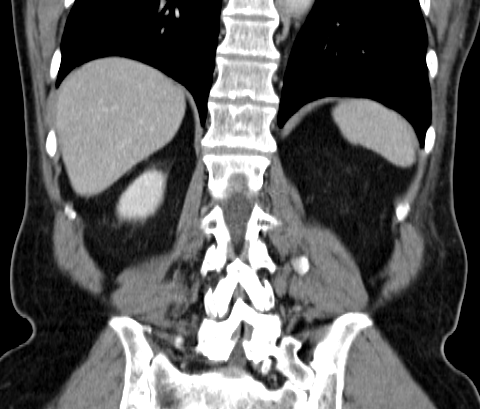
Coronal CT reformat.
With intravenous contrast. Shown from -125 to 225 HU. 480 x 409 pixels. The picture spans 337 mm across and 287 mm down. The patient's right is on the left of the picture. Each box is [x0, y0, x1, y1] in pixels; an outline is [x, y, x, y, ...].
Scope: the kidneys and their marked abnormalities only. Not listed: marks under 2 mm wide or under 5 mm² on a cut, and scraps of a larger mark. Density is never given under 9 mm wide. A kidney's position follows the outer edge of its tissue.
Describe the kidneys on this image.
Right kidney tissue: outline [147, 172, 156, 172, 164, 177, 165, 185, 161, 202, 151, 215, 142, 220, 123, 218, 119, 213, 119, 204, 123, 193, 132, 182, 143, 173]. The left kidney is not seen on this cut.
No focal abnormality is recorded in the right kidney on this cut.